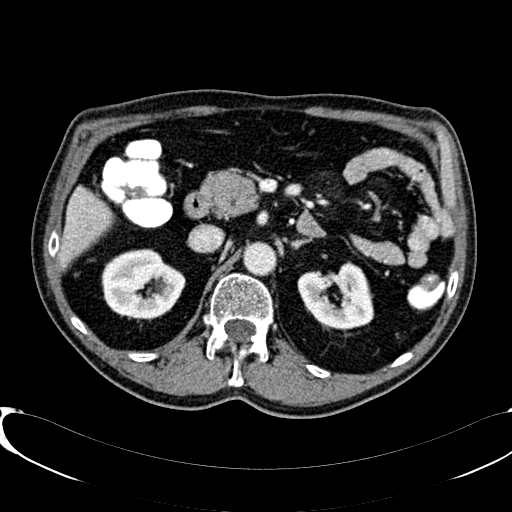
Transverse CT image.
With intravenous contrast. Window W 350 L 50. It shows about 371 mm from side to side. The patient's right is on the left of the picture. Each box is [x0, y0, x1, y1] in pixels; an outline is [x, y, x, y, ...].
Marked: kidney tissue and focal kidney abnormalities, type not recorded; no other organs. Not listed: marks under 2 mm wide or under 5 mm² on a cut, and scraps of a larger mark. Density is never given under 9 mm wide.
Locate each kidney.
Right kidney tissue: [102, 248, 187, 321]. Left kidney [296, 262, 375, 332].
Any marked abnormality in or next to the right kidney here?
No. No focal abnormality is marked in the right kidney on this image.
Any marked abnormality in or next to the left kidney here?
No. No focal abnormality is marked in the left kidney on this image.